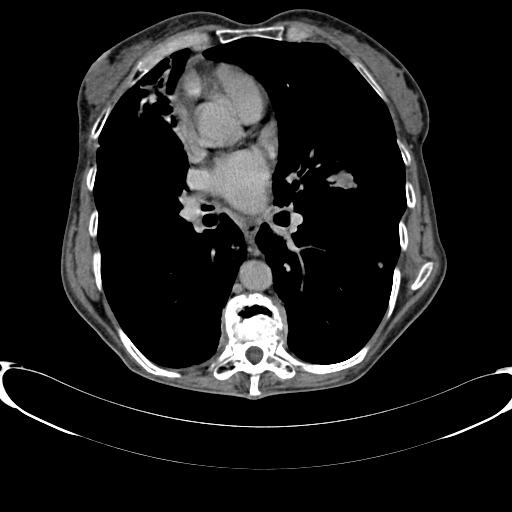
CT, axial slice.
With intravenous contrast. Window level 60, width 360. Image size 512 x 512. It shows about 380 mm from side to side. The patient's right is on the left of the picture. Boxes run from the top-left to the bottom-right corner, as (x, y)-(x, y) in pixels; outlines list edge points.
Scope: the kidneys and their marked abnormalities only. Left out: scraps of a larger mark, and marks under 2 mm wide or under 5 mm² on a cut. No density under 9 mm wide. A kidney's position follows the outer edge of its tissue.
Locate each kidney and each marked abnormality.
No kidney is on this slice, which lies roughly 8 cm above the level of the kidneys.